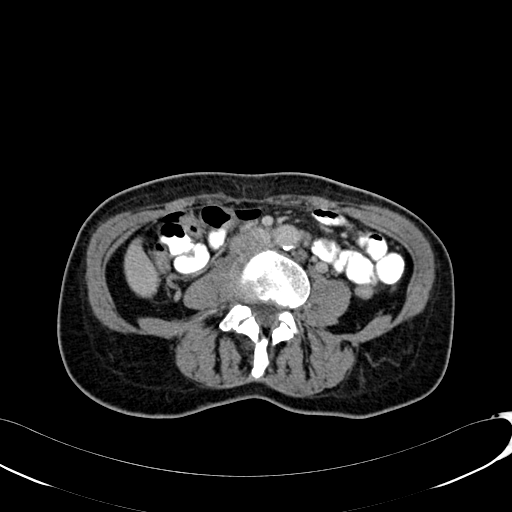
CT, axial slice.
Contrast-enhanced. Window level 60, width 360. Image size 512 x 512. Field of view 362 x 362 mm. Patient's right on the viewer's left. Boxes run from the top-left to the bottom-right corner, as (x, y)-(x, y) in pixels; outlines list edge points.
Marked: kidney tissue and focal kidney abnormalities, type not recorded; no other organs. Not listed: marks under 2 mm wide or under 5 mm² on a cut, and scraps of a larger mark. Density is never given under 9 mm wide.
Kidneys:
This slice is less than 3 cm below the level of the kidneys and shows no kidney.